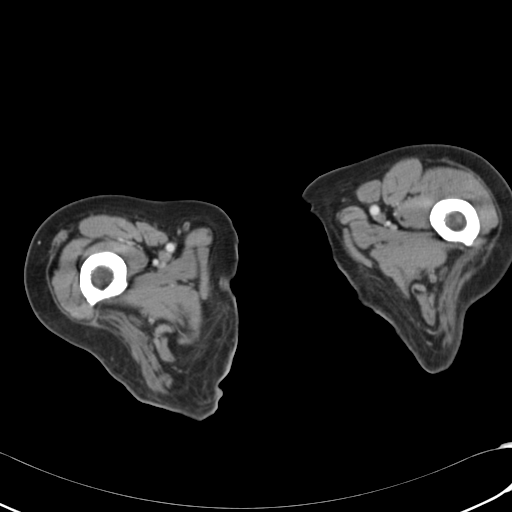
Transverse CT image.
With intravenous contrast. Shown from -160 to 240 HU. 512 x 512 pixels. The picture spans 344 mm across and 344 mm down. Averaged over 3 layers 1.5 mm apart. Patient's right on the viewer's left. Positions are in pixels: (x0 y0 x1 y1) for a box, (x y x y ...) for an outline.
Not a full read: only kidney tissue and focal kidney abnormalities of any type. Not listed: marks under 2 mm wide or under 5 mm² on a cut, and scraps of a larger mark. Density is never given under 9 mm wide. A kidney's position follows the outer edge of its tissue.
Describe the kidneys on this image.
This slice is roughly 25 cm below the level of the kidneys and shows no kidney.